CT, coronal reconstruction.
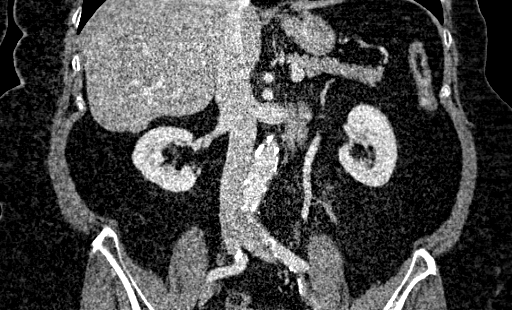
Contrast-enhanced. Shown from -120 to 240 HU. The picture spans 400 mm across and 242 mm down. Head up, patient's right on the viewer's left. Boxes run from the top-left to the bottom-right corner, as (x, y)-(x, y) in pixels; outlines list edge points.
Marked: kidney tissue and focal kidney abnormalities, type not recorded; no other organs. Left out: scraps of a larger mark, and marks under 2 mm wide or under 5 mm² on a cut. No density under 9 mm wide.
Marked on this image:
Right kidney tissue: outline (160, 127) (174, 127) (178, 129) (184, 129) (188, 131) (191, 135) (191, 139) (189, 140) (168, 142) (163, 147) (164, 165) (175, 170) (181, 170) (185, 166) (188, 166) (193, 171) (195, 175) (195, 183) (191, 189) (182, 192) (165, 189) (145, 176) (132, 160) (132, 154) (141, 138) (149, 131). Left kidney tissue: outline (361, 105) (372, 107) (384, 115) (396, 140) (396, 165) (388, 182) (380, 187) (370, 187) (358, 182) (354, 177) (348, 173) (348, 171) (342, 165) (339, 158) (340, 149) (344, 145) (347, 145) (349, 153) (361, 163) (369, 167) (374, 162) (374, 150) (368, 146) (365, 146) (360, 139) (353, 136) (353, 132) (348, 125) (349, 113) (356, 107) (359, 107).
No focal lesion is recorded in the right kidney on this cut.